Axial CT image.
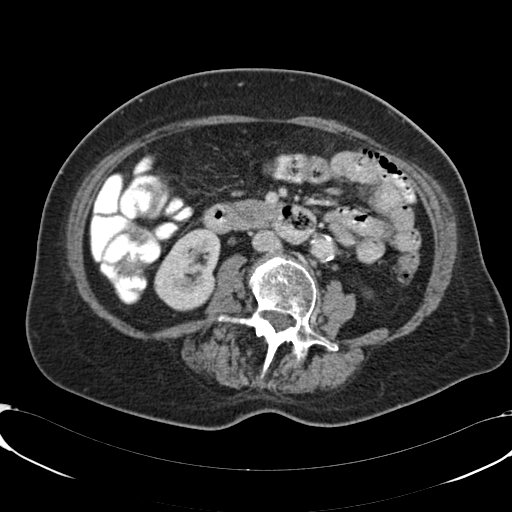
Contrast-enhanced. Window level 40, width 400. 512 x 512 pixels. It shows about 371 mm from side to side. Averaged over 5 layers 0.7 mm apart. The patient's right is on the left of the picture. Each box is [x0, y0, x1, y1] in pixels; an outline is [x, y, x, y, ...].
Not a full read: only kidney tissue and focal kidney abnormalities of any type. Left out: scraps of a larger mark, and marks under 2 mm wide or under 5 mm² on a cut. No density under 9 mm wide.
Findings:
Right kidney tissue: outline [199, 228, 206, 228, 217, 234, 221, 241, 221, 250, 218, 257, 218, 263, 215, 269, 211, 272, 215, 281, 214, 291, 211, 297, 205, 303, 192, 310, 177, 310, 169, 308, 161, 300, 154, 290, 154, 278, 156, 272, 159, 265, 172, 247, 190, 232]. This cut lies at the very end of the left kidney.
No focal abnormality is recorded in the right kidney on this cut.